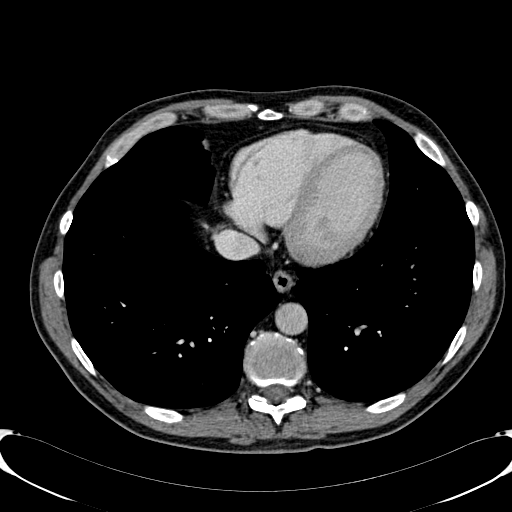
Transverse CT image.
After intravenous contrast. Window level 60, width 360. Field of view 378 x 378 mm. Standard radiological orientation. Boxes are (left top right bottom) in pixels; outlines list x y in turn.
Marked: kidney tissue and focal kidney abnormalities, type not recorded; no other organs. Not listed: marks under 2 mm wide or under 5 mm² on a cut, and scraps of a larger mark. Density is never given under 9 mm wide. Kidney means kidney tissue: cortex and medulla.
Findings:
The slice lies above the level of the kidney, by roughly 7 cm; no kidney tissue is cut.